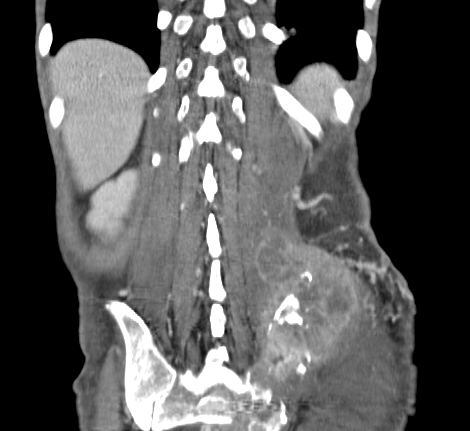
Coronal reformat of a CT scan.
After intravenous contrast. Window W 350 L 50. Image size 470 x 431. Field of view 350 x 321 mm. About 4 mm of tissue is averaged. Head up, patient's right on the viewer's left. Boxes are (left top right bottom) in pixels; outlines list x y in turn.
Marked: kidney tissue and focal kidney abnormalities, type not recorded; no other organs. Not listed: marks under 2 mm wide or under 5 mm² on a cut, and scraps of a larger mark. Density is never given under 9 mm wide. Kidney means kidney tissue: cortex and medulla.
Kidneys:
Right kidney (87 168 139 236). No left kidney on this image.
No focal abnormality is marked in the right kidney on this image.